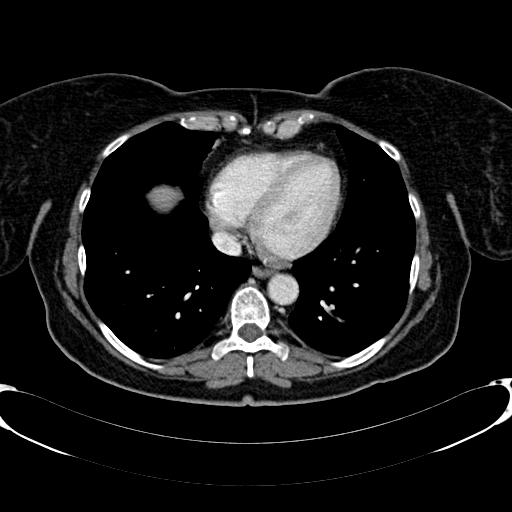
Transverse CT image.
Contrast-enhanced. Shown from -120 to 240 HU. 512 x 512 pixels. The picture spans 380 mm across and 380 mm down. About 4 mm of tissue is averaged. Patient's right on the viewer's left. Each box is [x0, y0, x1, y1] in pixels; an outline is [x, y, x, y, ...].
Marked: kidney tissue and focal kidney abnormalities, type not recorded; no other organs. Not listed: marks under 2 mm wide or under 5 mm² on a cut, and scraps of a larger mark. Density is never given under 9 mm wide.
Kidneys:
No kidney is on this slice, which lies roughly 9 cm above the level of the kidney.